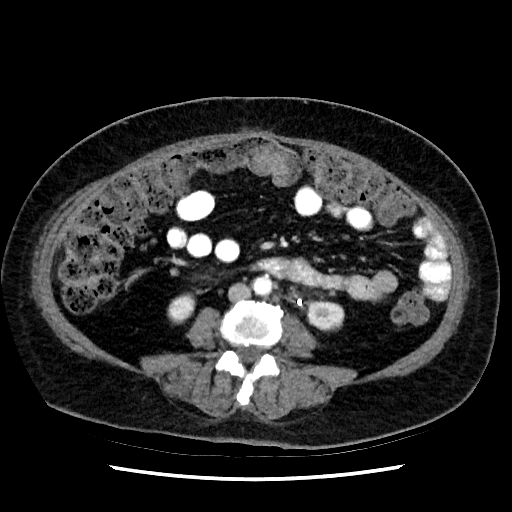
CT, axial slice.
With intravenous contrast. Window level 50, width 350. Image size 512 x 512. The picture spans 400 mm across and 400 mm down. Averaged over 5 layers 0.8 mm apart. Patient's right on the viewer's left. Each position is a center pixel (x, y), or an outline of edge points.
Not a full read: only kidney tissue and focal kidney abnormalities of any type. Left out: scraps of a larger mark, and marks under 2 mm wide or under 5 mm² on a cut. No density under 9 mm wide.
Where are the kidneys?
Right kidney tissue: outline (184, 294) (191, 294) (193, 300) (195, 301) (195, 307) (193, 308) (192, 314) (187, 319) (182, 321) (174, 321) (169, 315) (169, 307) (172, 304) (172, 302) (175, 298) (183, 296), cut through its lower third. Left kidney tissue: outline (311, 302) (332, 302) (335, 303) (336, 305) (342, 307) (344, 314) (342, 324) (338, 328) (330, 330) (320, 329) (317, 328) (316, 326) (312, 325) (308, 321) (307, 316) (307, 308); the slice crosses its lower third.
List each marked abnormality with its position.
No lesion is recorded in either kidney on this cut.